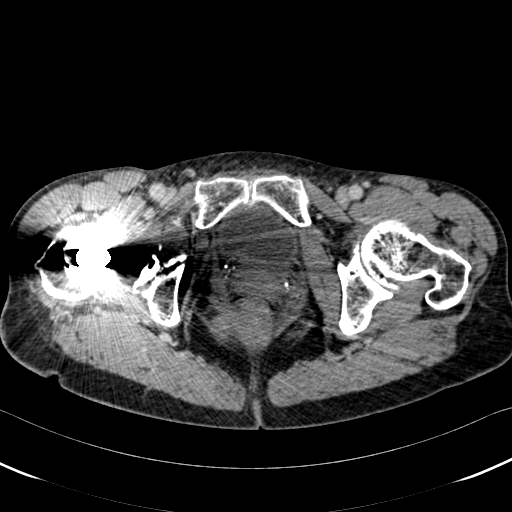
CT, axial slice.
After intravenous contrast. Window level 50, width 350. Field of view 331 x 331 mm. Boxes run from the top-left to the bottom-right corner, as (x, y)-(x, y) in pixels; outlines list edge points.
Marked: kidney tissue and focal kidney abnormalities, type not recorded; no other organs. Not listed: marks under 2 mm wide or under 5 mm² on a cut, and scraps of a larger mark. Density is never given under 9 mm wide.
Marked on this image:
This slice is about 12 cm below the level of the kidneys and shows no kidney.